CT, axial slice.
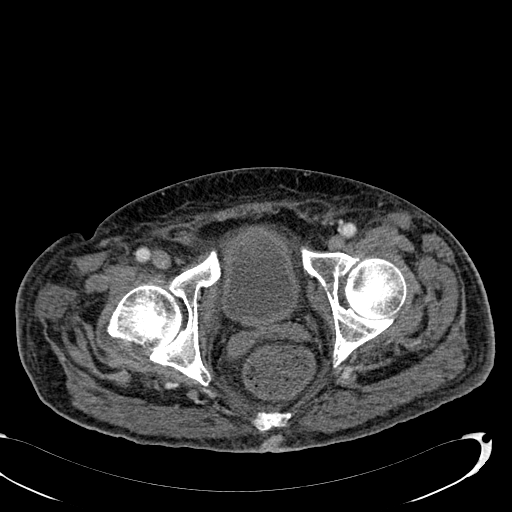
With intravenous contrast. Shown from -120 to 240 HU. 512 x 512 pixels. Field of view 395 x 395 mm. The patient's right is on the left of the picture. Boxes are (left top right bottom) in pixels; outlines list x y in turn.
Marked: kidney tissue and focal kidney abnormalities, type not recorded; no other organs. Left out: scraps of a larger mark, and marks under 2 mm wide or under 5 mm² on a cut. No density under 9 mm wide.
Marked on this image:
The slice lies below the level of the kidneys, by about 12 cm; no kidney tissue is cut.